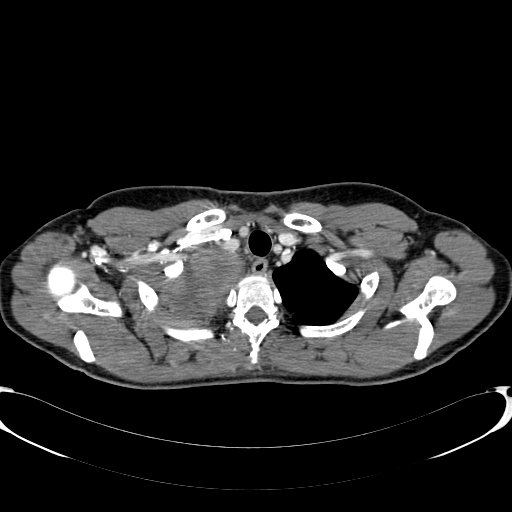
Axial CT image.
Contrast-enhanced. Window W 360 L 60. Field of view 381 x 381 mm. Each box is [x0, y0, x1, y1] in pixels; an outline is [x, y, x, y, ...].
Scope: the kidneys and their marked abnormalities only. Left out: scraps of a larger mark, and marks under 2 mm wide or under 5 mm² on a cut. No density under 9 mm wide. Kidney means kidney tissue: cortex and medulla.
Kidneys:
No kidney is on this slice, which lies roughly 24 cm above the level of the kidneys.